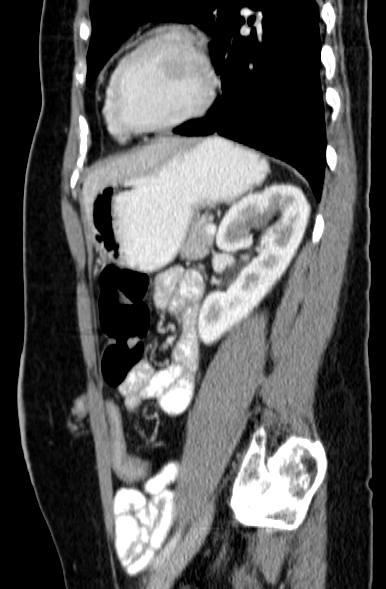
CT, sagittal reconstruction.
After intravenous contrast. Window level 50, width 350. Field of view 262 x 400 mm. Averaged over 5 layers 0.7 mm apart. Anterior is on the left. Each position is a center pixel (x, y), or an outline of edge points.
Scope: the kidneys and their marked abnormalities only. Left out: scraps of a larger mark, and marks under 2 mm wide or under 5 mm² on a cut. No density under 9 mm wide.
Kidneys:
Left kidney tissue: outline (283, 184) (297, 186) (306, 195) (310, 212) (302, 241) (284, 274) (278, 282) (251, 309) (248, 315) (230, 328) (214, 342) (211, 344) (206, 344) (203, 342) (199, 332) (199, 314) (204, 302) (212, 292) (220, 291) (226, 293) (252, 261) (258, 258) (264, 252) (261, 250) (259, 241) (261, 239) (263, 232) (266, 231) (270, 226) (268, 223) (254, 223) (250, 230) (250, 233) (252, 236) (250, 247) (233, 252) (227, 252) (220, 248) (217, 244) (217, 234) (221, 221) (227, 210) (234, 207) (236, 203) (240, 203) (248, 194) (258, 194) (271, 185).
No focal lesion is recorded in the left kidney on this cut.